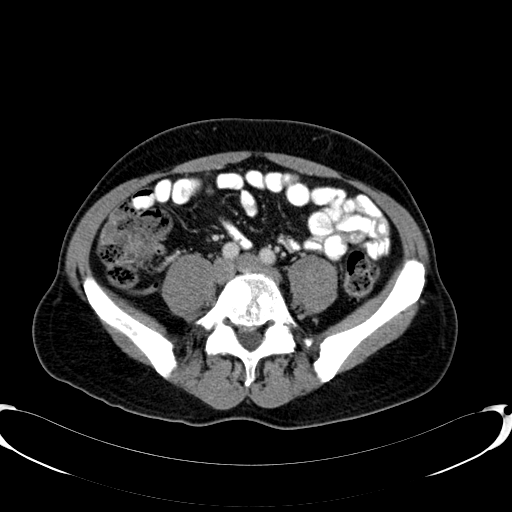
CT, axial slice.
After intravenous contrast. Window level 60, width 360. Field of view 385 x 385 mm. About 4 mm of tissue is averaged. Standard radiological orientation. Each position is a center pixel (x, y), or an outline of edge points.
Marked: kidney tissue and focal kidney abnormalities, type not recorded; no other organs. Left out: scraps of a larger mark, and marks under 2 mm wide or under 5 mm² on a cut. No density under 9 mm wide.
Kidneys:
This slice is roughly 3 cm below the level of the kidneys and shows no kidney.